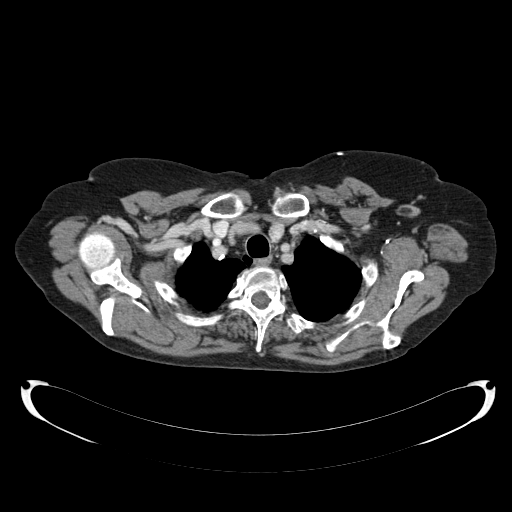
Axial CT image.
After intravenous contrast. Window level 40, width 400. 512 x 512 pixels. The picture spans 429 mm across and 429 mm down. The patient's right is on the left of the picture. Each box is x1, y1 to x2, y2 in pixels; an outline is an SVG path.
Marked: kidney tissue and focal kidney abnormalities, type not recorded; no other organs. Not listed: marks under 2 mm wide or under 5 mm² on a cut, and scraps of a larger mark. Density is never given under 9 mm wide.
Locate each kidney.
No kidney is on this slice, which lies roughly 22 cm above the level of the kidney.
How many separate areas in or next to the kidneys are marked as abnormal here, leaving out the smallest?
None.